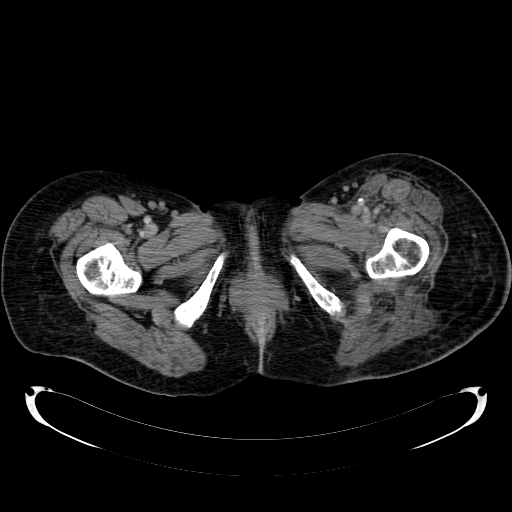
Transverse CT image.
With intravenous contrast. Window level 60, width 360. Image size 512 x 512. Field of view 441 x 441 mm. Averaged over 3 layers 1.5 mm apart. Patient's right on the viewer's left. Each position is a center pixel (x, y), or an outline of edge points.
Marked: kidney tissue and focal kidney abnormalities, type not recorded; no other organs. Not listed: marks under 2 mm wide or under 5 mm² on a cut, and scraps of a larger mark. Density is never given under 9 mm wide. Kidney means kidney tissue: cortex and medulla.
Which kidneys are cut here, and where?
No kidney is on this slice, which lies about 18 cm below the level of the kidneys.
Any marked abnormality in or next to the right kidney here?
No.
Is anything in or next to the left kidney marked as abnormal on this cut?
No.